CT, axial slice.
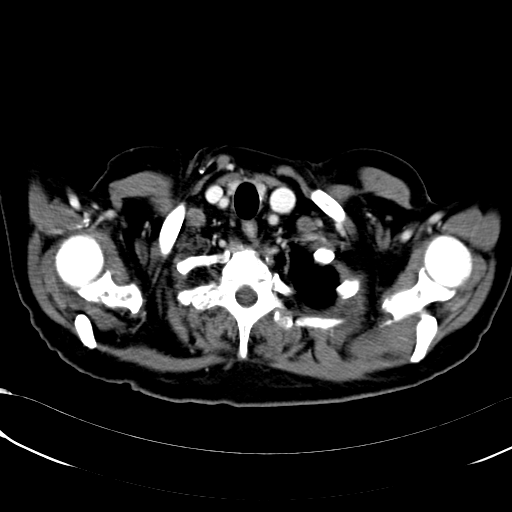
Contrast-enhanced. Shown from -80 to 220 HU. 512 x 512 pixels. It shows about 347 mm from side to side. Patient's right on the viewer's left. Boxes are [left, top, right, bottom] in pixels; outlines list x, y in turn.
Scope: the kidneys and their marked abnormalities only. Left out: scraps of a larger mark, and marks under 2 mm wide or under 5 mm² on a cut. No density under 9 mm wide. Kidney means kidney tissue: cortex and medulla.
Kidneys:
This slice is about 22 cm above the level of the kidneys and shows no kidney.